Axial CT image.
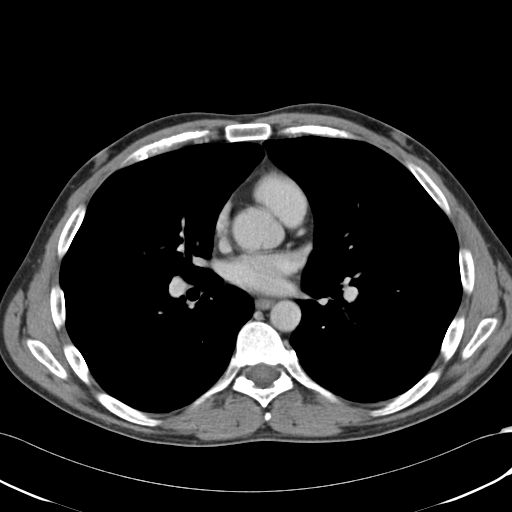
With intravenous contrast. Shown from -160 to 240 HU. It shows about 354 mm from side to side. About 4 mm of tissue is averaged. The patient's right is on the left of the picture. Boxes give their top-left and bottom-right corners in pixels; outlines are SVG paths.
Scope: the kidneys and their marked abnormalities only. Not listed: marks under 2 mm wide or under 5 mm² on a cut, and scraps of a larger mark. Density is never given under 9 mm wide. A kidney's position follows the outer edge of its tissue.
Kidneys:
No kidney is on this slice, which lies roughly 15 cm above the level of the kidneys.